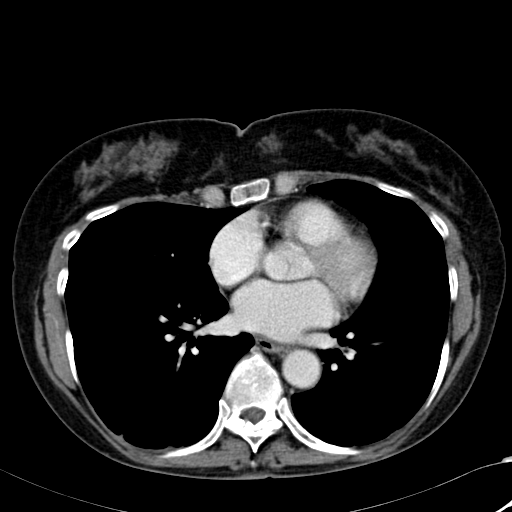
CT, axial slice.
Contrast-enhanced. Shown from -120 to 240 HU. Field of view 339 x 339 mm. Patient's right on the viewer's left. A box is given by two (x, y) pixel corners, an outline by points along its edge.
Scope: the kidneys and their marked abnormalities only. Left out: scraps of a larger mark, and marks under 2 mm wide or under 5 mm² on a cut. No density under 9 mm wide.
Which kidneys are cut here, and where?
No kidney is on this slice, which lies roughly 10 cm above the level of the kidney.
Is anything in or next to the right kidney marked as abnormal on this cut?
No.
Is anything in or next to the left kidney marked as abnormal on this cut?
No.